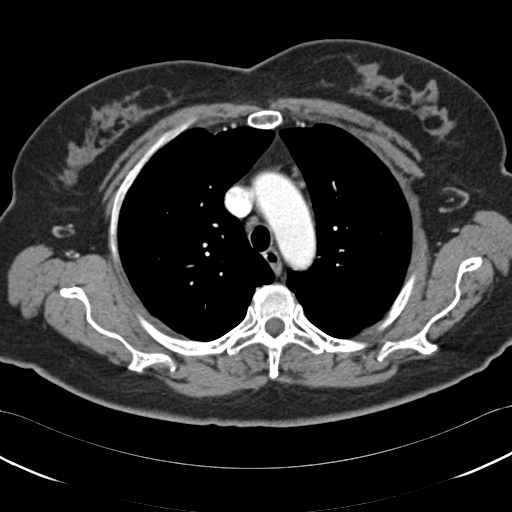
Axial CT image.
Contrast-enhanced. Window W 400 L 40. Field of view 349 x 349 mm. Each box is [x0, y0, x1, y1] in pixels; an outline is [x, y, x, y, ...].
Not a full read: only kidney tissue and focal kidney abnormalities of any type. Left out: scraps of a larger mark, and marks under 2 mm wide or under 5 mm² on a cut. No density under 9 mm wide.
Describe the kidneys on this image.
The slice lies above the level of the kidneys, by about 16 cm; no kidney tissue is cut.